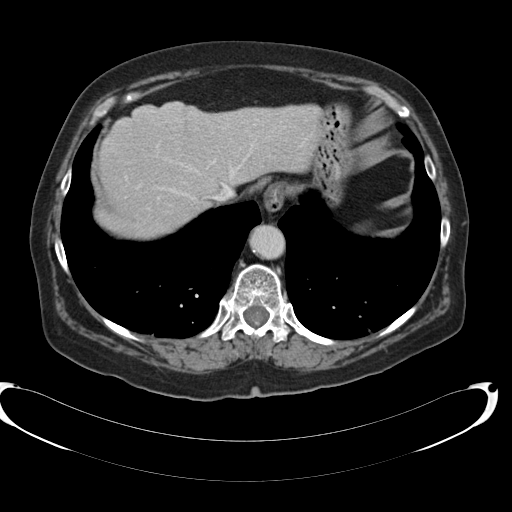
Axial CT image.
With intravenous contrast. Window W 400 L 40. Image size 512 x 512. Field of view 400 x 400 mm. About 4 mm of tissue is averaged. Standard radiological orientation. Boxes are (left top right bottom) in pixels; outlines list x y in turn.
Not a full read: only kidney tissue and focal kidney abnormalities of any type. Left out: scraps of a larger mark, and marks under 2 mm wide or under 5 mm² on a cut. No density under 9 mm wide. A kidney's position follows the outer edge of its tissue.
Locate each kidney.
This slice is roughly 5 cm above the level of the kidneys and shows no kidney.
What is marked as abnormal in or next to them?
None.